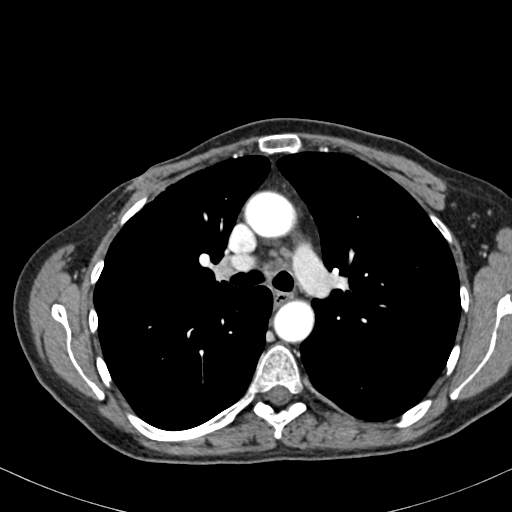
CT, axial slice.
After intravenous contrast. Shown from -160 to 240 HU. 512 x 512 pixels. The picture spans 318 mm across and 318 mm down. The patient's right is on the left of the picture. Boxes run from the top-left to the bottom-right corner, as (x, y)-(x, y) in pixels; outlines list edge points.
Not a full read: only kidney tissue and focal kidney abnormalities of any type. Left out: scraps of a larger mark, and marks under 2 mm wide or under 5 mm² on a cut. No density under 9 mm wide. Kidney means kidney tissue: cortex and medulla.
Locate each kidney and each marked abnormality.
The slice lies above the level of the kidneys, by about 16 cm; no kidney tissue is cut.